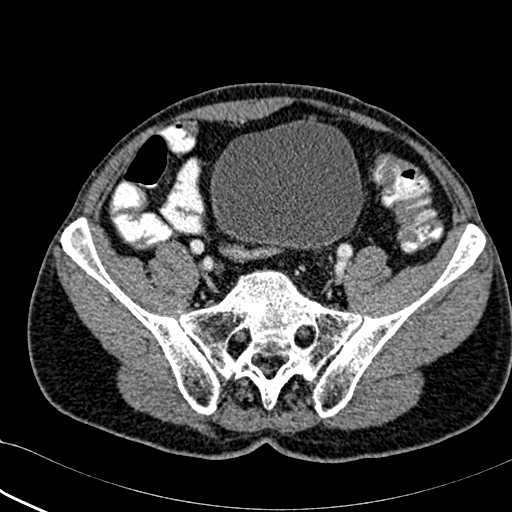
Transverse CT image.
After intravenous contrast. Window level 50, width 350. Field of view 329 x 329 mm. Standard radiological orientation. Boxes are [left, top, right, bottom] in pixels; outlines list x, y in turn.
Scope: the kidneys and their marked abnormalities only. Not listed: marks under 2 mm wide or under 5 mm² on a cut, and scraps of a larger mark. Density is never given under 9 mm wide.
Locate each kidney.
The slice lies below the level of the kidney, by roughly 9 cm; no kidney tissue is cut.
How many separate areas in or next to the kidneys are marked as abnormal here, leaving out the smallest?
None.